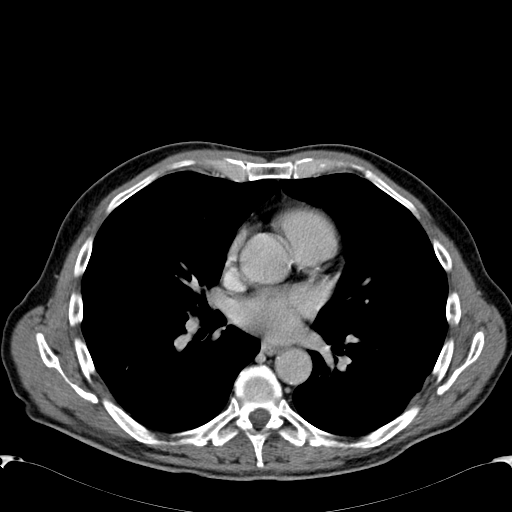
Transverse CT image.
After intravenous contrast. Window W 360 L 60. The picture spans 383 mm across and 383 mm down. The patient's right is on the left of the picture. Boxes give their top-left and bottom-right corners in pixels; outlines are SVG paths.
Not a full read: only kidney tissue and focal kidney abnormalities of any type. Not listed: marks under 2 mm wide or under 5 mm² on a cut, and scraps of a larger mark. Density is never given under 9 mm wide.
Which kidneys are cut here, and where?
This slice is about 11 cm above the level of the kidneys and shows no kidney.
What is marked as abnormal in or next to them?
None.